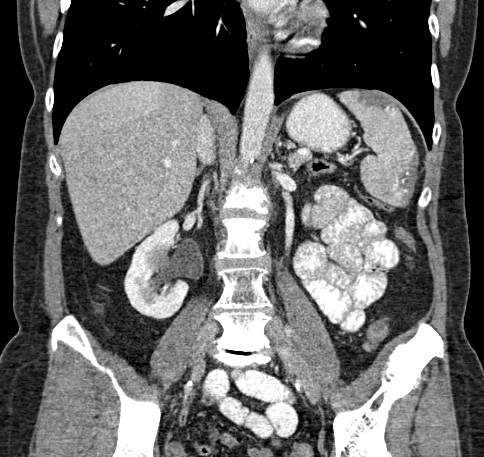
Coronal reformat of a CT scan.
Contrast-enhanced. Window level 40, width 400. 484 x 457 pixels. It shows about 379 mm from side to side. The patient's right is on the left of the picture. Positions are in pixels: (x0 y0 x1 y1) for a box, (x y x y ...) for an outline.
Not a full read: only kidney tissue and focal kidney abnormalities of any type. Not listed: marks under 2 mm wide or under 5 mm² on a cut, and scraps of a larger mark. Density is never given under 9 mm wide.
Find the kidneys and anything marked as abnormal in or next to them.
Right kidney (123 219 190 319). The left kidney is not seen on this cut.
The right kidney shows no marked focal abnormality here.